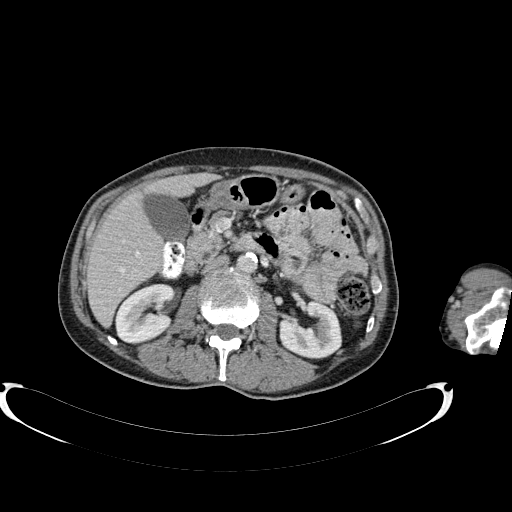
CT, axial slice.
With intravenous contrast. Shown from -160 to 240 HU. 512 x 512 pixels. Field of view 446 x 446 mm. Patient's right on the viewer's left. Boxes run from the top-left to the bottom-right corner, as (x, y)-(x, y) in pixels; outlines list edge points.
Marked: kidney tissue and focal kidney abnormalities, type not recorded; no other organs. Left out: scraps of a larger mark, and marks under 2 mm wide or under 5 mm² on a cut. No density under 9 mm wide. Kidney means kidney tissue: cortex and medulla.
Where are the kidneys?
Right kidney tissue: (114, 282)-(176, 345); the slice crosses its middle third. Left kidney (278, 300)-(344, 361), cut through its middle third.
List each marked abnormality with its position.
No focal abnormality is marked in either kidney on this image.